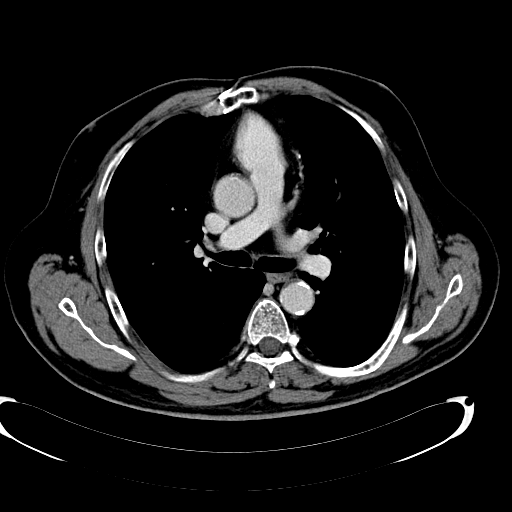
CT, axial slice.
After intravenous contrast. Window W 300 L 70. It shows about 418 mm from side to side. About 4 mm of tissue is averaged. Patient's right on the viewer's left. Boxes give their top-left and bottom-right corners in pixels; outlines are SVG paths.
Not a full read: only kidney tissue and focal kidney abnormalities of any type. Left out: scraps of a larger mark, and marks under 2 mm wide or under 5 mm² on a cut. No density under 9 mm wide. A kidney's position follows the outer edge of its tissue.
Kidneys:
No kidney is on this slice, which lies roughly 16 cm above the level of the kidneys.